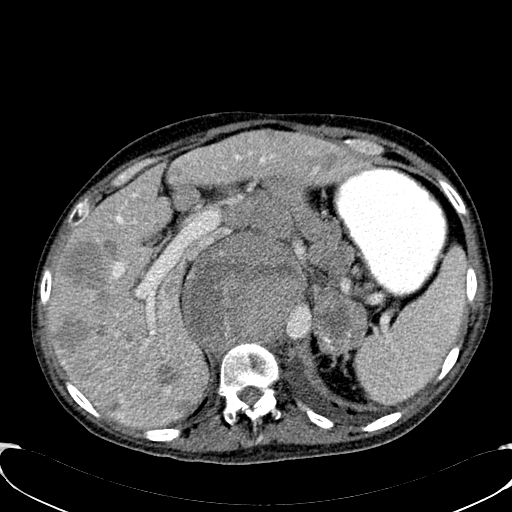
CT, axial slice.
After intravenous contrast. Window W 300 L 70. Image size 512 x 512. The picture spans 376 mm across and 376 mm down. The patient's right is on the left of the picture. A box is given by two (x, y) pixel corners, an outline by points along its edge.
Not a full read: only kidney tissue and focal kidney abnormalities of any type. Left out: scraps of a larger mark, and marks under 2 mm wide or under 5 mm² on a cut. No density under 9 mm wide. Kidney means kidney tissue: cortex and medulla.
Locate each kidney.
The slice lies above the level of the kidneys, by less than 3 cm; no kidney tissue is cut.
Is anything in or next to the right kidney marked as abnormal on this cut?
No.
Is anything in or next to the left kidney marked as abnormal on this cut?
No.